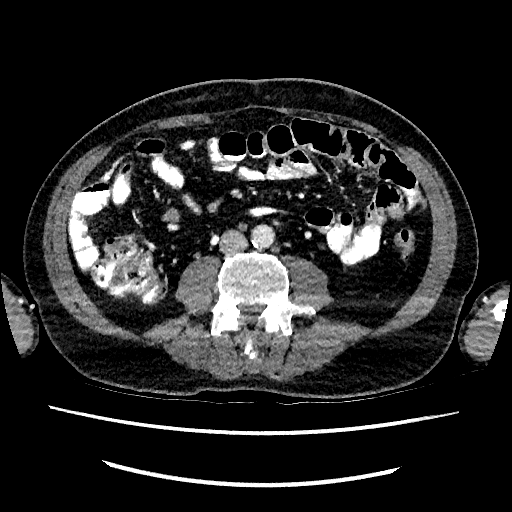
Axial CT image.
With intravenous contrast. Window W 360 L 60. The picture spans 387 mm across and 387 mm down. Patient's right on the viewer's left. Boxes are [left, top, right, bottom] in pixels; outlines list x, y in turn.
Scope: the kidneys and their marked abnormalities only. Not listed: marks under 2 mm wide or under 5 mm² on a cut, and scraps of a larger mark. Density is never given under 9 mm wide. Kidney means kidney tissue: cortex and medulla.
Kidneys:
This slice is less than 3 cm below the level of the kidney and shows no kidney.